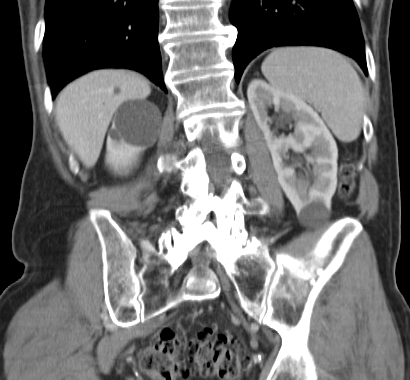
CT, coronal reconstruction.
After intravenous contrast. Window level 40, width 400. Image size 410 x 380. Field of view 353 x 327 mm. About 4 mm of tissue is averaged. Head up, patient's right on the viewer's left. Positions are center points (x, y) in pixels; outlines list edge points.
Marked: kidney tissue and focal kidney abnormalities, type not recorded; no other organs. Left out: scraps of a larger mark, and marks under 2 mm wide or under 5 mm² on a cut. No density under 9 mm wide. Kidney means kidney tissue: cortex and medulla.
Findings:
Right kidney tissue: outline (109, 136) (117, 142) (119, 142) (122, 138) (127, 143) (131, 145) (136, 146) (149, 145) (149, 147) (141, 153) (128, 172) (125, 174) (119, 174) (110, 168) (109, 163) (107, 161) (108, 137). Left kidney tissue: outline (252, 79) (262, 79) (268, 83) (273, 89) (276, 89) (278, 92) (290, 94) (306, 103) (322, 119) (327, 129) (333, 136) (338, 150) (338, 183) (334, 196) (331, 200) (331, 210) (324, 203) (313, 202) (297, 212) (281, 189) (275, 166) (273, 164) (271, 153) (266, 143) (263, 131) (258, 126) (249, 106) (247, 89).
4.8 x 4.4 cm focal lesion of the right kidney, medial upper third, outline (127, 99) (145, 99) (147, 101) (154, 103) (159, 109) (163, 121) (163, 129) (155, 143) (152, 145) (130, 145) (125, 142) (122, 136) (121, 137) (120, 142) (114, 141) (109, 136) (109, 130) (111, 128) (115, 128) (113, 115) (118, 106); average density 5 HU, close to water in density. The left kidney has a focal lesion of 2.9 x 2.2 cm, lower third, at center (314, 215); about 15 HU inside, near water density.
Summary: two marked focal lesions; the largest, on the right, measures 4.8 x 4.4 cm.